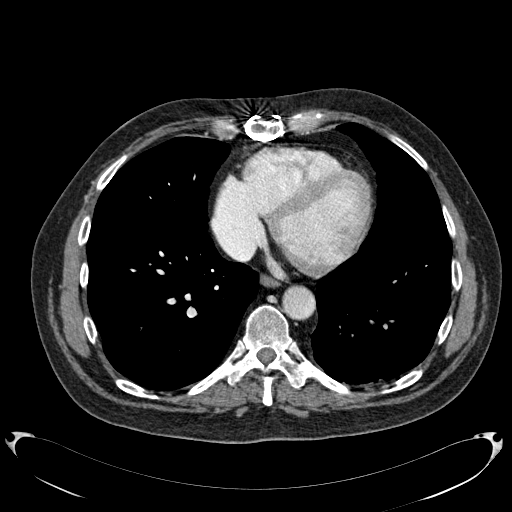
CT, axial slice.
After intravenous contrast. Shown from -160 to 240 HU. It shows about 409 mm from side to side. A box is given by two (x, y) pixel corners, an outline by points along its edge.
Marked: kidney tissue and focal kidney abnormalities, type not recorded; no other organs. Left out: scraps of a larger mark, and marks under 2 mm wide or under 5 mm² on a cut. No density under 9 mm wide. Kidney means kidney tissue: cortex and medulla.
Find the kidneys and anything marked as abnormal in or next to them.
No kidney is on this slice, which lies roughly 6 cm above the level of the kidneys.